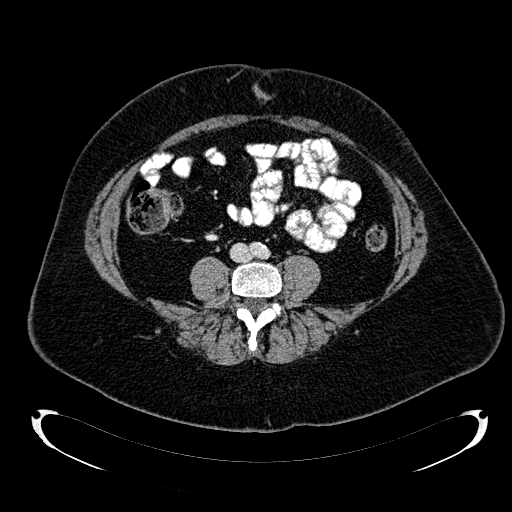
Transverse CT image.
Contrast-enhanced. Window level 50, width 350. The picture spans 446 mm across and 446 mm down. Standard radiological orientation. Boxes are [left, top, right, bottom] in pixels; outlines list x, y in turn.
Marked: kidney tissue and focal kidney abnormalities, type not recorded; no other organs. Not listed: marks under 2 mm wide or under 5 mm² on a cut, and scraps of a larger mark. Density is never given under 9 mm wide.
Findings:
No kidney is on this slice, which lies less than 3 cm below the level of the kidneys.